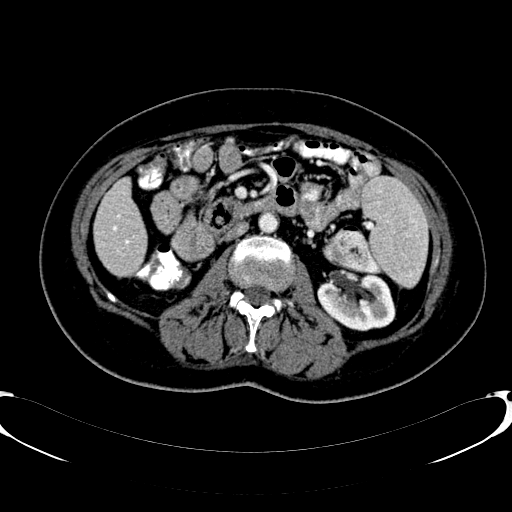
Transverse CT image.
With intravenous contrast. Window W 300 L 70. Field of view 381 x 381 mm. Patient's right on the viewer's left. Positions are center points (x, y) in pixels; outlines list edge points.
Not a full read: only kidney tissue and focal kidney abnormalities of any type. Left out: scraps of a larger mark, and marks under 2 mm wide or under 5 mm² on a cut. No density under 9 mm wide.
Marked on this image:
The right kidney ends at about this level. Left kidney tissue: outline (367, 277) (378, 277) (385, 281) (391, 292) (392, 300) (394, 302) (395, 317) (385, 326) (380, 328) (372, 328) (368, 330) (354, 330) (339, 322) (324, 310) (319, 304) (317, 294) (320, 287) (325, 285) (336, 285) (338, 287) (338, 290) (347, 299) (362, 306) (364, 305) (366, 302) (369, 303) (371, 301) (371, 293) (362, 284) (362, 281), cut through its interpolar region.
No focal lesion is recorded in the left kidney on this cut.